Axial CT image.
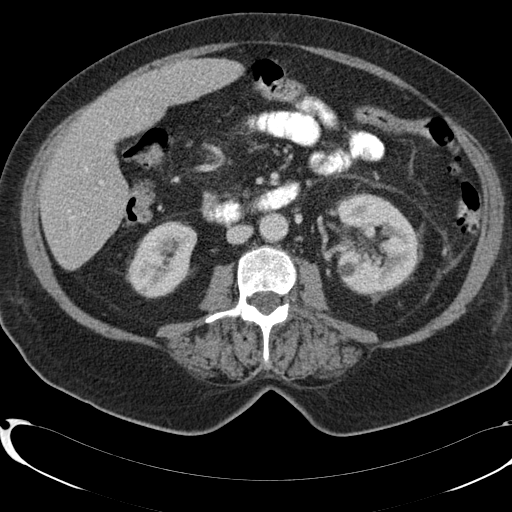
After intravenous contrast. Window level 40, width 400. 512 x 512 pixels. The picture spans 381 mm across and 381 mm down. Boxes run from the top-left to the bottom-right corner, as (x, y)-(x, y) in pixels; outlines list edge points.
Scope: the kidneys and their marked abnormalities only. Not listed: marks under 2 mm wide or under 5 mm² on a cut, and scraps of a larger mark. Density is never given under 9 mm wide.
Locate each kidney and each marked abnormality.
Right kidney (127, 220)-(199, 299), cut through its lower pole. Left kidney tissue: outline (357, 195) (371, 195) (375, 196) (376, 198) (386, 200) (387, 202) (392, 204) (407, 219) (407, 221) (411, 224) (415, 232) (415, 238) (417, 239) (418, 255) (417, 267) (415, 268) (413, 274) (406, 281) (397, 286) (396, 288) (387, 290) (386, 292) (379, 292) (374, 294) (357, 293) (345, 285) (341, 280) (341, 276) (351, 276) (354, 273) (354, 266) (352, 264) (348, 263) (339, 266) (340, 257) (348, 252) (359, 252) (361, 254) (360, 260) (362, 262) (368, 261) (380, 267) (385, 265) (388, 260) (387, 254) (382, 247) (383, 243) (388, 240) (388, 233) (385, 227) (383, 227) (381, 224) (380, 224) (379, 226) (347, 227) (344, 226) (344, 224) (341, 222) (339, 215) (340, 203) (344, 200) (352, 198) (353, 196).
- The left kidney has an abnormality of 13 x 11 mm, posteromedial part, at (339, 262)-(355, 278); average density 10 HU, near water density, hypodense to the adjacent parenchyma (115 HU).